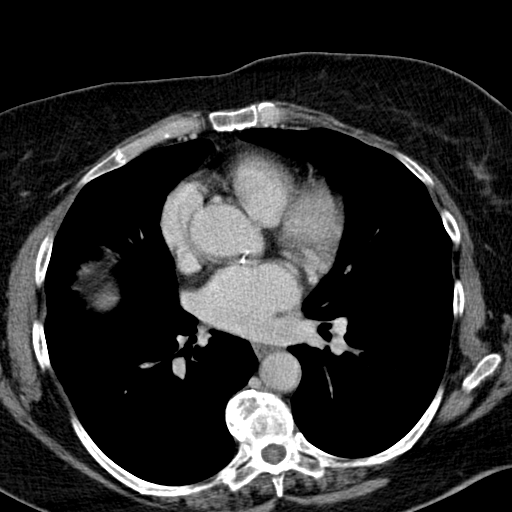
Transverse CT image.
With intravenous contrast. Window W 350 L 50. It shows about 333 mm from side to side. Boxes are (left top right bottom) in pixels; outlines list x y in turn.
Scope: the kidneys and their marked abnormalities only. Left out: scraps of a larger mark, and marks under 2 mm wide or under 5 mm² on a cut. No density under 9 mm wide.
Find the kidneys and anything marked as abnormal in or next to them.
The slice lies above the level of the kidneys, by about 12 cm; no kidney tissue is cut.